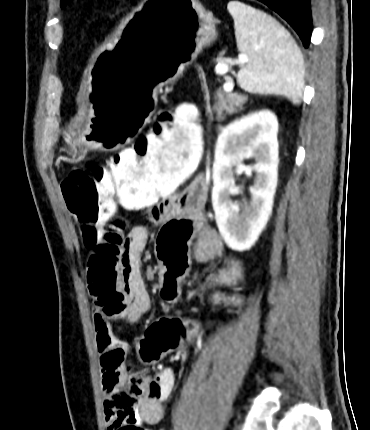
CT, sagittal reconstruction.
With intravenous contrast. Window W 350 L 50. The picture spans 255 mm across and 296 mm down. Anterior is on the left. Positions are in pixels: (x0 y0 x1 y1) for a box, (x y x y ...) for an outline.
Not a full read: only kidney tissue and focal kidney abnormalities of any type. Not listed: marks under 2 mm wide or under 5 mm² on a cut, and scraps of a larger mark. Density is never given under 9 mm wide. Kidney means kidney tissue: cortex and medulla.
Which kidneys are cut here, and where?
Left kidney tissue: (209 109 281 254).
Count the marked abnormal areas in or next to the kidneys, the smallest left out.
None.
The left kidney shows no marked focal lesion here.